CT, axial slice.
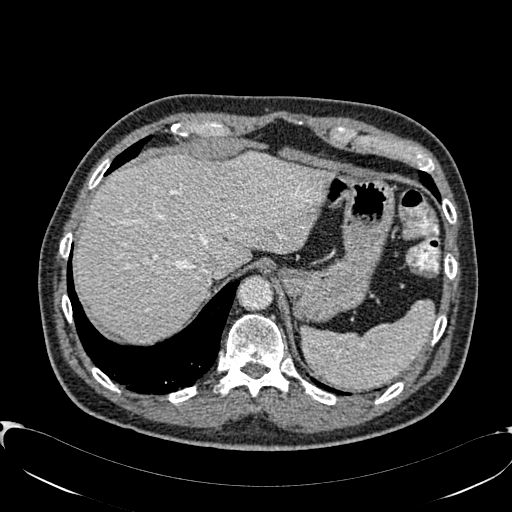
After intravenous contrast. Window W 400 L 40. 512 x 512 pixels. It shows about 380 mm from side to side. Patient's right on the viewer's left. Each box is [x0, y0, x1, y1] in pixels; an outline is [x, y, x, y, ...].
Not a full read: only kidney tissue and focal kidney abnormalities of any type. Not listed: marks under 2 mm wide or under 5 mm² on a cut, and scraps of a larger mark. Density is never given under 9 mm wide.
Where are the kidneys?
This slice is less than 3 cm above the level of the kidney and shows no kidney.
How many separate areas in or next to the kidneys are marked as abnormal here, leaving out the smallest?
None.